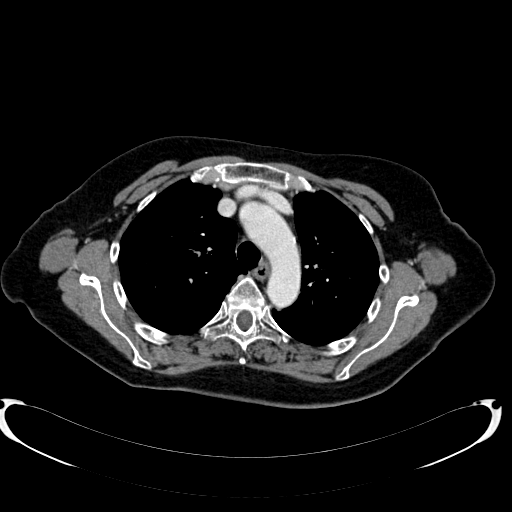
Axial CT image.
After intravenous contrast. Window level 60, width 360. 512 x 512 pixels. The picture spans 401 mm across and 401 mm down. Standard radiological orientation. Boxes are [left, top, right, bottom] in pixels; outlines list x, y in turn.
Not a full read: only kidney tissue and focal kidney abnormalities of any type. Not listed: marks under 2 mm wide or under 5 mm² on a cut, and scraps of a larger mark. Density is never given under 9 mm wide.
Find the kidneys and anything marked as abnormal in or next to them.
The slice lies above the level of the kidneys, by roughly 18 cm; no kidney tissue is cut.